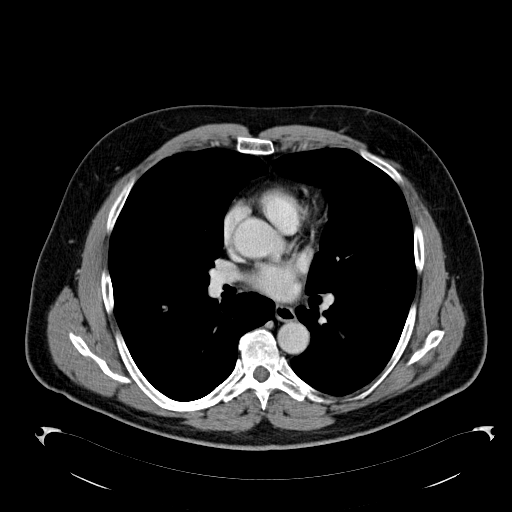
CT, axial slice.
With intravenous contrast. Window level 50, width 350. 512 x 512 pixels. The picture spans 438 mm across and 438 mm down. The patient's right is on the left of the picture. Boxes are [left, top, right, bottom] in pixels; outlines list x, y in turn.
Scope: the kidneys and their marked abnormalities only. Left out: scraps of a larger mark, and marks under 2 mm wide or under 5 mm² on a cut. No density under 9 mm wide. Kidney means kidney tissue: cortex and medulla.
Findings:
This slice is roughly 15 cm above the level of the kidneys and shows no kidney.